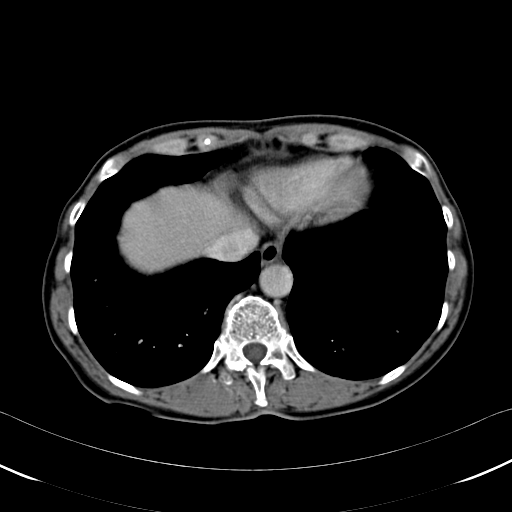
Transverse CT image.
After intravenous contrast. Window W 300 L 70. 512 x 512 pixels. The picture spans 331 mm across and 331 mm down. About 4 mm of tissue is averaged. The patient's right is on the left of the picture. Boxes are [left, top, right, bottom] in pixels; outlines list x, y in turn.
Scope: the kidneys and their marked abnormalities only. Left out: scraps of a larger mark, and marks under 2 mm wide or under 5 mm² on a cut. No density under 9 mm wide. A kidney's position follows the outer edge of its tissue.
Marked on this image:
No kidney is on this slice, which lies about 5 cm above the level of the kidneys.